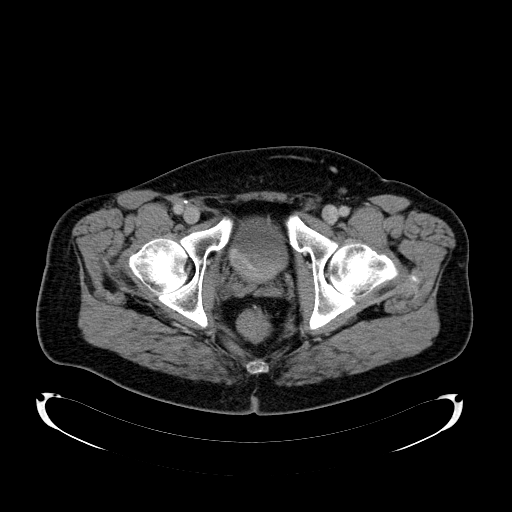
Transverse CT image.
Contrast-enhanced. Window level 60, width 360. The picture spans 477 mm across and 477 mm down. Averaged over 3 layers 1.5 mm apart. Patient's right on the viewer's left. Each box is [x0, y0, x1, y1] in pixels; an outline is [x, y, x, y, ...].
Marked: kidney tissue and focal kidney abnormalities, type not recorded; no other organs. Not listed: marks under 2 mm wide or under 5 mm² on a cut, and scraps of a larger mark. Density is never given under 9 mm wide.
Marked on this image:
No kidney is on this slice, which lies roughly 21 cm below the level of the kidneys.